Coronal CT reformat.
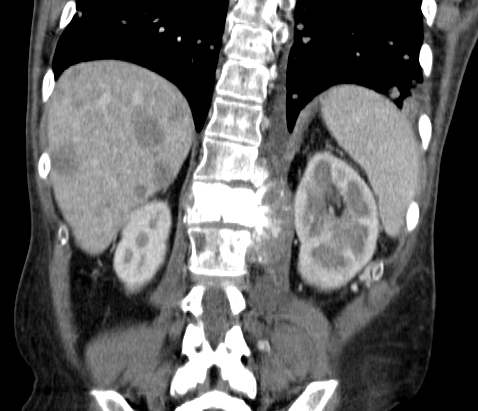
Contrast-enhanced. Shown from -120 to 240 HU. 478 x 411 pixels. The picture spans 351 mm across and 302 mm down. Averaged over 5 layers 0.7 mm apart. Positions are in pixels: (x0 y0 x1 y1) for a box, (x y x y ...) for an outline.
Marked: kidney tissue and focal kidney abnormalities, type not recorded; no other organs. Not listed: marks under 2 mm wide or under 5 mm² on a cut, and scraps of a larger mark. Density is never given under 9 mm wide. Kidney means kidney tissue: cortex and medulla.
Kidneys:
Right kidney tissue: (113 200 173 291). Left kidney (293 151 380 289).
No focal abnormality is recorded in either kidney on this cut.